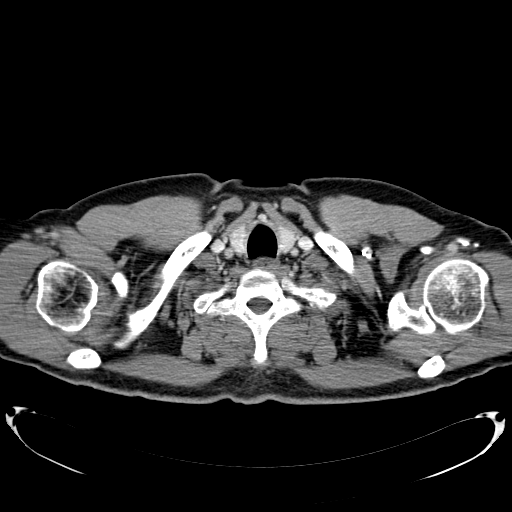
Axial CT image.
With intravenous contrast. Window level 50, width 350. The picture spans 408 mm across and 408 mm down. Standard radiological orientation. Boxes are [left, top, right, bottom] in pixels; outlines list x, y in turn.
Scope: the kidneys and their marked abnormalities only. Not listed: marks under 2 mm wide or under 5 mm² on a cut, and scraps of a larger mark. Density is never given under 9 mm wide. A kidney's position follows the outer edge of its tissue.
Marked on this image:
No kidney is on this slice, which lies about 31 cm above the level of the kidneys.